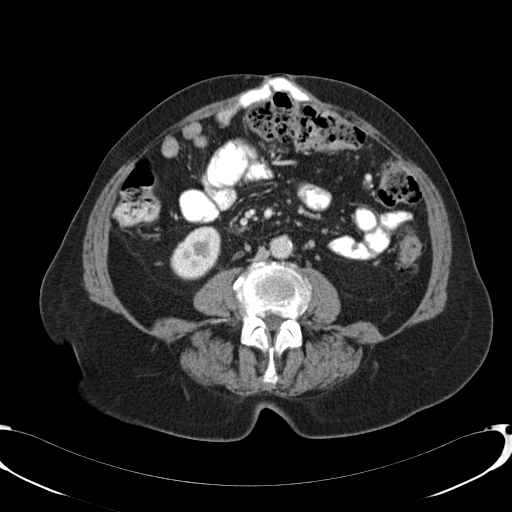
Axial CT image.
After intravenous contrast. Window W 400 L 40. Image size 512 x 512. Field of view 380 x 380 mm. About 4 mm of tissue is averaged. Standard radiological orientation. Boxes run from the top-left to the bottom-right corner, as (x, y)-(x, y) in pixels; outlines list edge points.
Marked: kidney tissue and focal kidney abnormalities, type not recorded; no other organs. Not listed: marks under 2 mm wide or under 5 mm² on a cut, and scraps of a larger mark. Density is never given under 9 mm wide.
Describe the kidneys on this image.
Right kidney tissue: outline (201, 227) (211, 227) (219, 235) (219, 253) (215, 262) (206, 273) (196, 278) (182, 277) (173, 266) (173, 256) (179, 245) (190, 234) (199, 230) (199, 228), cut through its lower pole. The left kidney is not seen on this cut.
No focal abnormality is marked in the right kidney on this image.